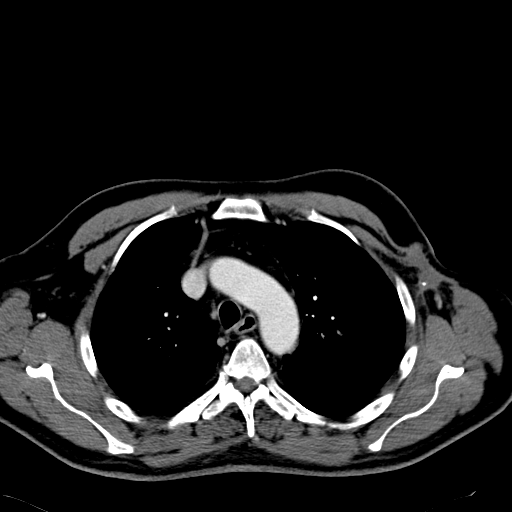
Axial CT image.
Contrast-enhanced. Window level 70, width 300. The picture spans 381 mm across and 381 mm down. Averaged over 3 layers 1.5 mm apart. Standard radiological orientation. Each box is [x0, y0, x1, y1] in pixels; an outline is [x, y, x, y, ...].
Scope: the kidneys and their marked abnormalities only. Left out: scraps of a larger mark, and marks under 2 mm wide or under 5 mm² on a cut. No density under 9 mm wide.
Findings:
The slice lies above the level of the kidneys, by about 19 cm; no kidney tissue is cut.